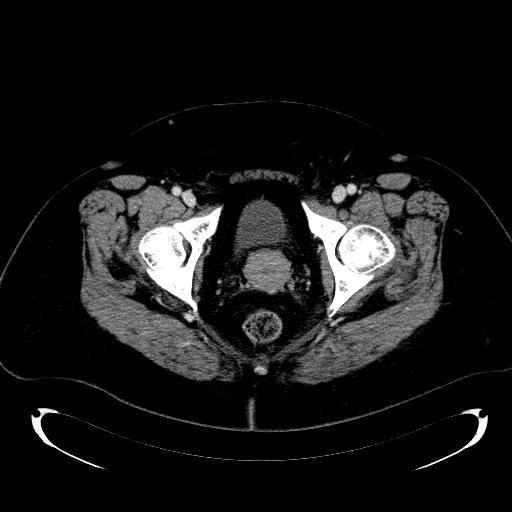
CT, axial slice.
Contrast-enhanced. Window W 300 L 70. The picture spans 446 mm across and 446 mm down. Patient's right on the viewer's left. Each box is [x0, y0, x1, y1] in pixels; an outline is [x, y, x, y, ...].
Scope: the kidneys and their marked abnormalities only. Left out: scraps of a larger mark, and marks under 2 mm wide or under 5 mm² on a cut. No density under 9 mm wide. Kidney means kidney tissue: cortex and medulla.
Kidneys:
This slice is about 15 cm below the level of the kidneys and shows no kidney.